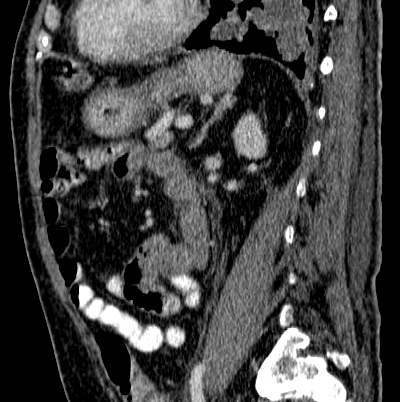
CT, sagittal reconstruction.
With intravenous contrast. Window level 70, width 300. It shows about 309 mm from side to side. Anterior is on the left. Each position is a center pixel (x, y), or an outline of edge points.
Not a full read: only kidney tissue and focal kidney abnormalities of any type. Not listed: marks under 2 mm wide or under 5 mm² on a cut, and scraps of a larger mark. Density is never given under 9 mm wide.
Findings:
Left kidney tissue: outline (246, 113) (253, 113) (257, 117) (261, 125) (262, 131) (266, 136) (266, 152) (259, 159) (246, 159) (243, 156) (239, 155) (239, 153) (236, 150) (235, 141) (233, 139) (233, 133) (235, 131) (237, 123) (241, 117) (243, 117).
The left kidney shows no marked abnormality here.